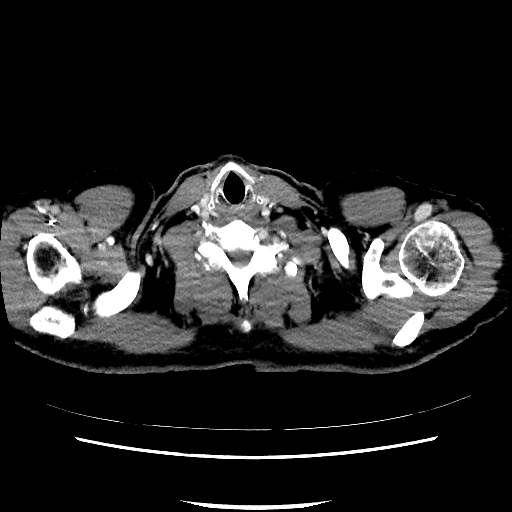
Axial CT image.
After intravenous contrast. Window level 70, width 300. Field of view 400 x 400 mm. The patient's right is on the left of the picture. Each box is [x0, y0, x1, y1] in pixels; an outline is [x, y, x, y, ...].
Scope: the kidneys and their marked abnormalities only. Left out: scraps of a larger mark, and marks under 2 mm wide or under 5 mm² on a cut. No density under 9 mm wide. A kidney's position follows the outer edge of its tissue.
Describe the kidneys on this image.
The slice lies above the level of the kidneys, by about 29 cm; no kidney tissue is cut.